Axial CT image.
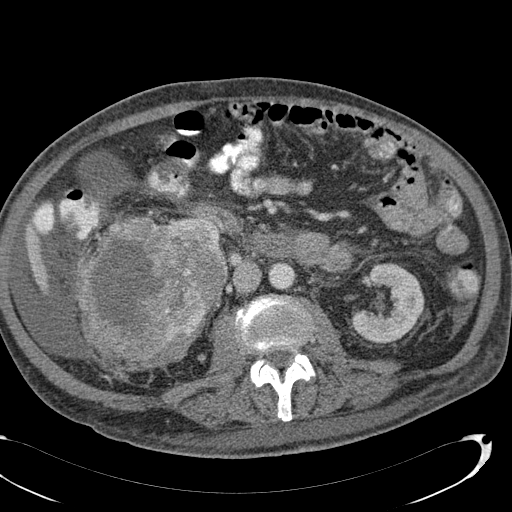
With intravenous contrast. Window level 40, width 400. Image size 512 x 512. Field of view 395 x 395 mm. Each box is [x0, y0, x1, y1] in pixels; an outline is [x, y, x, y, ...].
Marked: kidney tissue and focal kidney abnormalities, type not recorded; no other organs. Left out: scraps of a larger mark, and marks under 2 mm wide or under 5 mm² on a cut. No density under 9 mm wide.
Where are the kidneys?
Right kidney tissue: in two parts, outline [186, 218, 204, 219, 211, 222, 218, 227, 219, 229, 219, 245, 223, 250, 228, 262, 229, 280, 226, 282, 224, 282, 223, 264, 215, 251, 214, 244, 204, 232, 201, 230, 190, 230, 180, 233, 174, 228, 168, 226, 169, 223, 177, 222, 178, 220, 182, 220] and [184, 313, 203, 337]. Left kidney tissue: [351, 262, 426, 345].
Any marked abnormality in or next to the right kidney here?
Yes. The right kidney has a lesion of 128 x 110 mm, outline [130, 220, 146, 220, 157, 226, 170, 226, 181, 233, 189, 230, 202, 230, 205, 232, 214, 243, 215, 250, 223, 263, 224, 285, 221, 294, 222, 301, 220, 306, 208, 314, 204, 329, 195, 339, 187, 354, 181, 357, 179, 360, 168, 364, 132, 372, 119, 372, 104, 365, 100, 361, 100, 356, 97, 353, 95, 353, 94, 350, 92, 348, 90, 349, 83, 339, 80, 330, 80, 286, 77, 264, 78, 260, 82, 255, 93, 253, 99, 247, 105, 231, 111, 225, 120, 221]; average density 50 HU, darker than the nearby kidney tissue (about 105 HU).
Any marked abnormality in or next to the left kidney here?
No. No lesion is recorded in the left kidney on this cut.